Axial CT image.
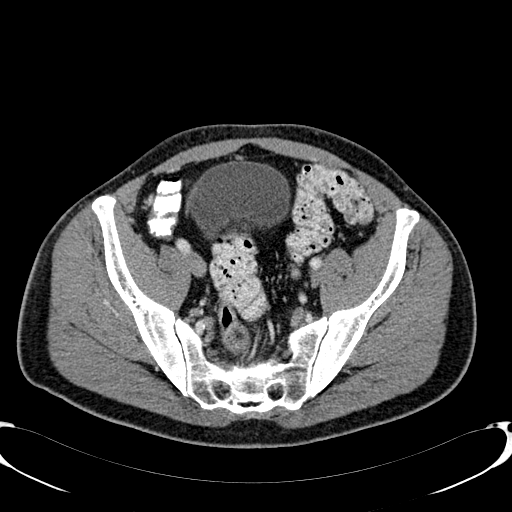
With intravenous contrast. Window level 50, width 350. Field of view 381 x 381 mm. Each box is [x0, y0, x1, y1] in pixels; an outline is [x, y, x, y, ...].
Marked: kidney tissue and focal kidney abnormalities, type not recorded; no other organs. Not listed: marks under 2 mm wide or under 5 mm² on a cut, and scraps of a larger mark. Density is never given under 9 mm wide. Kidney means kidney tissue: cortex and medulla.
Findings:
No kidney is on this slice, which lies about 13 cm below the level of the kidneys.